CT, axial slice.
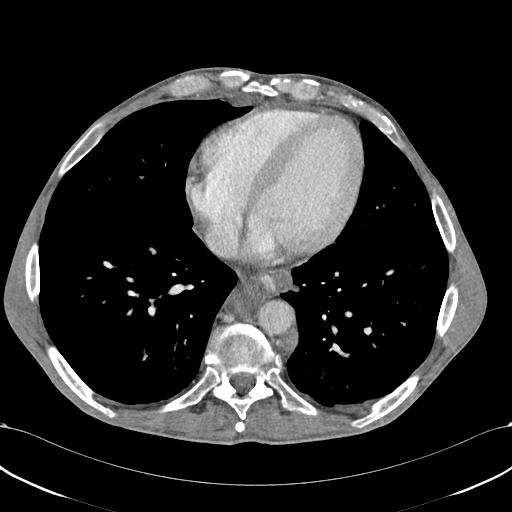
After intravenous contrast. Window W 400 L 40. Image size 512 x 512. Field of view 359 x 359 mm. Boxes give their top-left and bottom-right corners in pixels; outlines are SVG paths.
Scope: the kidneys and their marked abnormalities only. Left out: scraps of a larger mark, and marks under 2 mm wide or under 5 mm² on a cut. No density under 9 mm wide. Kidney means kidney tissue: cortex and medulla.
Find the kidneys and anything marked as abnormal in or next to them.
This slice is about 12 cm above the level of the kidney and shows no kidney.